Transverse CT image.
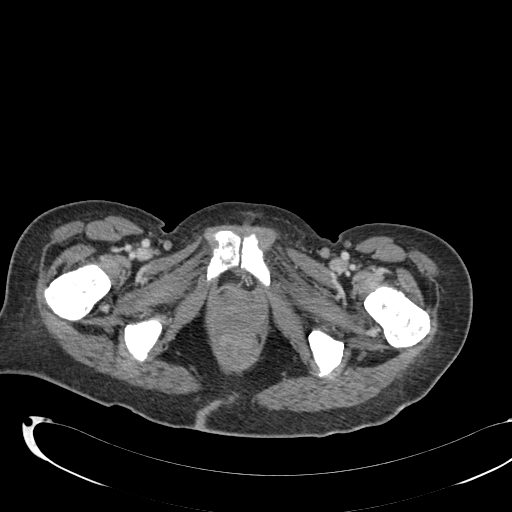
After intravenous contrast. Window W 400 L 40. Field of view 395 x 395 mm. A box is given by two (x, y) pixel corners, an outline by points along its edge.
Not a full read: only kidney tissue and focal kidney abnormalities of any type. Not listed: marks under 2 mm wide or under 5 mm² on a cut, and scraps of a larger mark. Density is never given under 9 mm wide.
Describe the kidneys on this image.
This slice is roughly 17 cm below the level of the kidneys and shows no kidney.